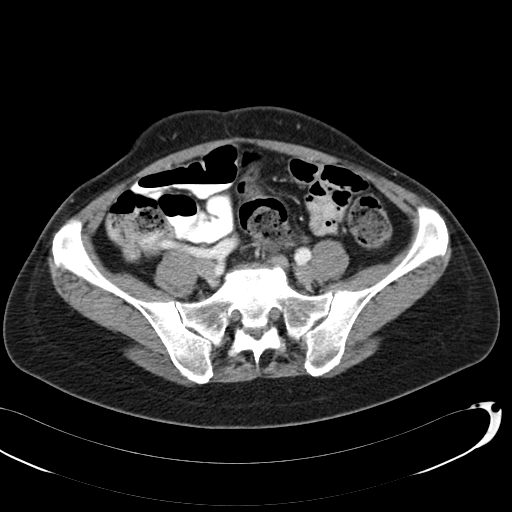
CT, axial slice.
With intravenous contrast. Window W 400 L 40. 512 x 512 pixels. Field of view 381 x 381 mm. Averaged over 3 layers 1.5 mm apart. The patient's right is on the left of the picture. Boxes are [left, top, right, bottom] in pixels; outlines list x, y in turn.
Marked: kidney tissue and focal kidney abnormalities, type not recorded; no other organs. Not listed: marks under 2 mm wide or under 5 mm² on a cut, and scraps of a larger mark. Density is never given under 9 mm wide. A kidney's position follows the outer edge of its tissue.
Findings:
The slice lies below the level of the kidneys, by about 6 cm; no kidney tissue is cut.